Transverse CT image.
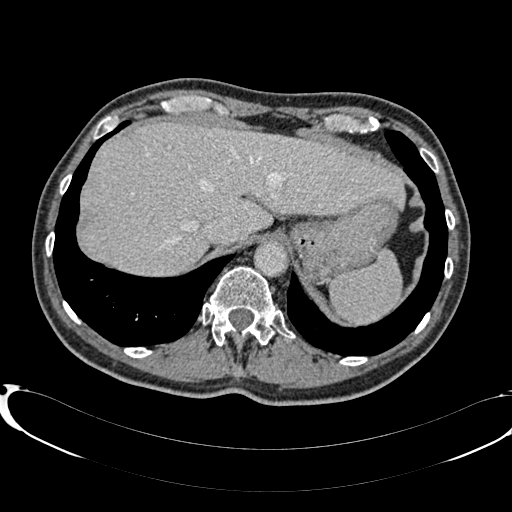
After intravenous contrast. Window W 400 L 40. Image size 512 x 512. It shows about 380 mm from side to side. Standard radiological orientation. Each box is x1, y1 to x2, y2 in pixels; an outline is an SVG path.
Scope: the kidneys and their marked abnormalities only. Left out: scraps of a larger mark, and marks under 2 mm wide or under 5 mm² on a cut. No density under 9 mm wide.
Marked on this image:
No kidney is on this slice, which lies roughly 6 cm above the level of the kidney.